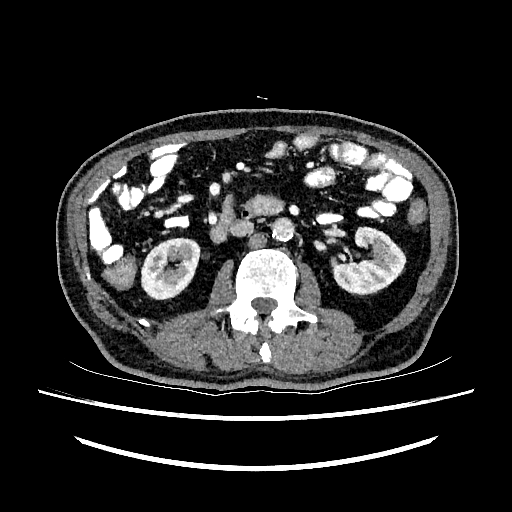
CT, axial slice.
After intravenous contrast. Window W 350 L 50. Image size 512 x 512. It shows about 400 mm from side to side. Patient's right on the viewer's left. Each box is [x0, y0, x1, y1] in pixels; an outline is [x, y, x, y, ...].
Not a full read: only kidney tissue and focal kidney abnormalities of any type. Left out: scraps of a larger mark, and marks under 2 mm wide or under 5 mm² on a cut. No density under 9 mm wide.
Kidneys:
Right kidney tissue: [139, 236, 202, 300], at the level of its lower third. Left kidney tissue: [329, 224, 408, 298], cut through its middle third.
No focal abnormality is marked in either kidney on this image.